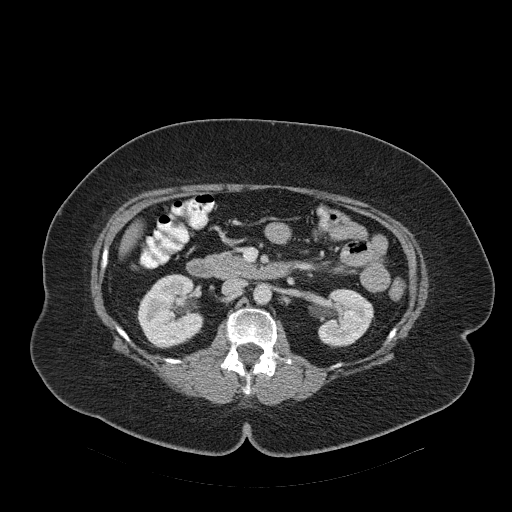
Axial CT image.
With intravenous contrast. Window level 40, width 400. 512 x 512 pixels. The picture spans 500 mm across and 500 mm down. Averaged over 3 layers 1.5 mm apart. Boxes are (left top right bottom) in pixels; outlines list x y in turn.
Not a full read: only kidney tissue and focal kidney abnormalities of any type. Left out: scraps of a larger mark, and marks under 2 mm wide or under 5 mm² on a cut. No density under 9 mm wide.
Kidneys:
Right kidney tissue: (136 273 205 349); the slice crosses its mid portion. Left kidney tissue: (317 287 375 347), at the level of its mid portion.
No focal lesion is recorded in either kidney on this cut.